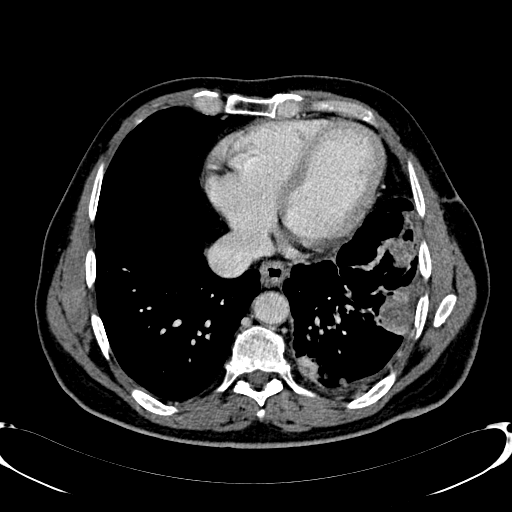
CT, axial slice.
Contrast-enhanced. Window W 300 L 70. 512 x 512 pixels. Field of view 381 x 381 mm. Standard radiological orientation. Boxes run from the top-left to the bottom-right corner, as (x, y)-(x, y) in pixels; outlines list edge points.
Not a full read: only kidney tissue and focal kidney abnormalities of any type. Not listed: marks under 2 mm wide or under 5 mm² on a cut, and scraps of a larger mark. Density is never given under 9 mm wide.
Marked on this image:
The slice lies above the level of the kidneys, by roughly 10 cm; no kidney tissue is cut.